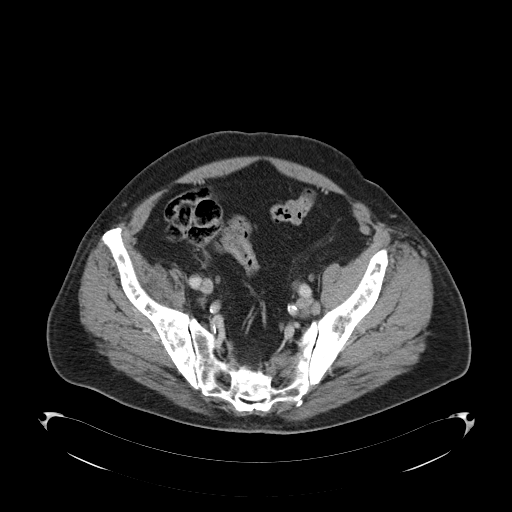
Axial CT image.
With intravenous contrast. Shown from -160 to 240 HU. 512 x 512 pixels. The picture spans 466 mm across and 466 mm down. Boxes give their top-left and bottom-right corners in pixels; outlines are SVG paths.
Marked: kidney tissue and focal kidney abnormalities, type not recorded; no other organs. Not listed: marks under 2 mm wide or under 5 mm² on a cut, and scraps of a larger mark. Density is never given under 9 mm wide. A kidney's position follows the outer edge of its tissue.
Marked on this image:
This slice is about 14 cm below the level of the kidneys and shows no kidney.